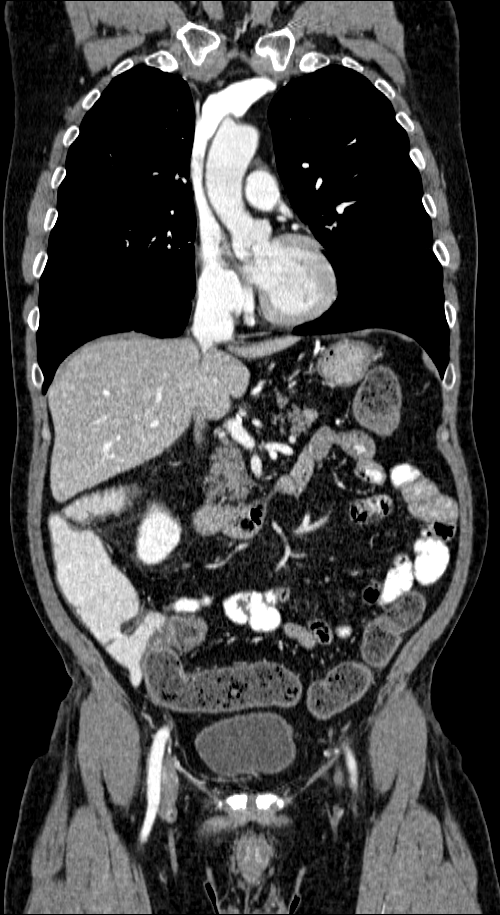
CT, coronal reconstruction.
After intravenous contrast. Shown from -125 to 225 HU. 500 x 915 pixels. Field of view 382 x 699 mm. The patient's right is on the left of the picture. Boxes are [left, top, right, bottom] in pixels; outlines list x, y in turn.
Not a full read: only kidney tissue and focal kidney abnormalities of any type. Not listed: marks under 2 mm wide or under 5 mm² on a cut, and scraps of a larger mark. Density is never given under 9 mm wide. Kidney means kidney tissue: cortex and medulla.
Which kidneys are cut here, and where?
Right kidney [137, 507, 181, 566]. The left kidney is not seen on this cut.
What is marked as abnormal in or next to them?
None to list on this cut.